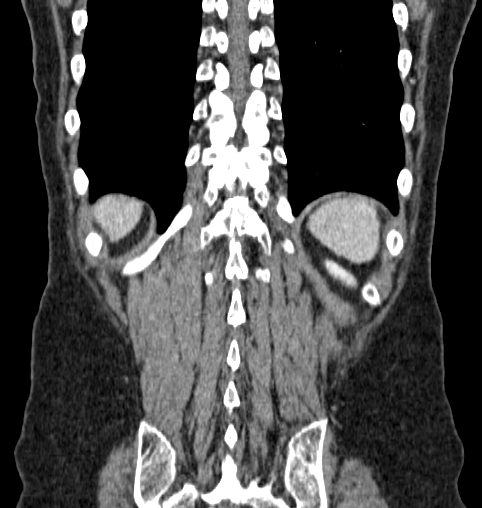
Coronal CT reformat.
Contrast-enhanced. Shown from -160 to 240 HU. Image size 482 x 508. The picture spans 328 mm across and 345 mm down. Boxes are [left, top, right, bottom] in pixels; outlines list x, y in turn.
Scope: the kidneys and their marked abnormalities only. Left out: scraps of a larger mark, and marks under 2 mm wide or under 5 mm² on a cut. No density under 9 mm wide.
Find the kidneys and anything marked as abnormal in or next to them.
The right kidney is not seen on this cut. Left kidney tissue: outline [329, 260, 337, 263, 342, 269, 345, 269, 348, 271, 356, 282, 353, 285, 345, 285, 336, 278, 332, 278, 327, 271, 325, 263].
The left kidney shows no marked focal lesion here.